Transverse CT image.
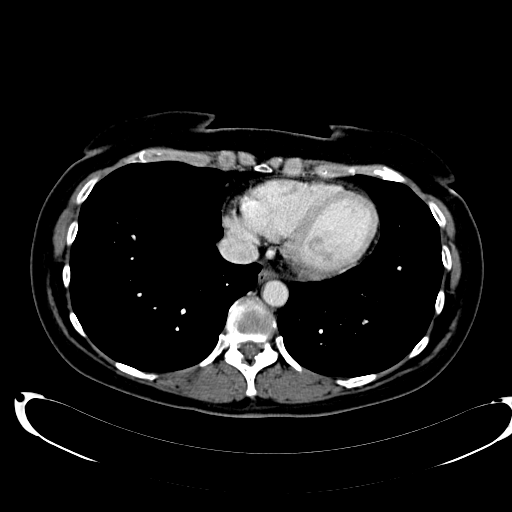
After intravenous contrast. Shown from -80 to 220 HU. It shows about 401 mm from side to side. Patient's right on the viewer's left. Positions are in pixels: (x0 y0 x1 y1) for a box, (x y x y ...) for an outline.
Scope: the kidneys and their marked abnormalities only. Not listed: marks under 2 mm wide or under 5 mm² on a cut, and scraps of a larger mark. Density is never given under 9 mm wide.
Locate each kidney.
The slice lies above the level of the kidneys, by roughly 7 cm; no kidney tissue is cut.
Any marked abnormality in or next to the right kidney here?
No.
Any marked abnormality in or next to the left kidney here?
No.